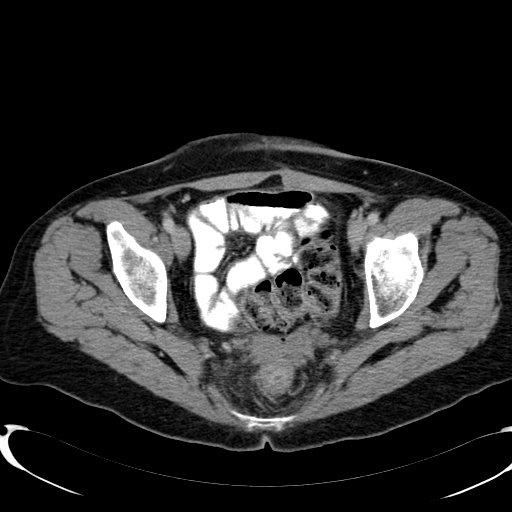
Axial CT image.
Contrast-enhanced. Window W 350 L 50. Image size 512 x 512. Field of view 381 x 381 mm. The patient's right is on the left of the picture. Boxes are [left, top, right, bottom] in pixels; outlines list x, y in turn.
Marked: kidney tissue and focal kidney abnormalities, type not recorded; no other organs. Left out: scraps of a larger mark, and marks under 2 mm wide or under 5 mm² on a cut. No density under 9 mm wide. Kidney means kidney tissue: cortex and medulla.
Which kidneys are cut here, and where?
This slice is roughly 12 cm below the level of the kidneys and shows no kidney.
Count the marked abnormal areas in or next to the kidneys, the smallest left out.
None.